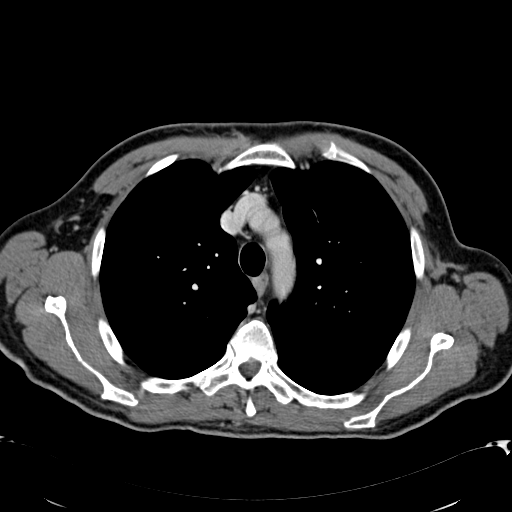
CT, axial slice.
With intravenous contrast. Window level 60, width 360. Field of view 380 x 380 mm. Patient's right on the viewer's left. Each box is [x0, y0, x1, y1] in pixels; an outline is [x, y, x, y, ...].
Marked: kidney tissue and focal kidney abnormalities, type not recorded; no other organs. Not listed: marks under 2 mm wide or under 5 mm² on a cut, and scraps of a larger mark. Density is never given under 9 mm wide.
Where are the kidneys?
The slice lies above the level of the kidneys, by roughly 19 cm; no kidney tissue is cut.
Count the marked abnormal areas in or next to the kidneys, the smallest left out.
None.